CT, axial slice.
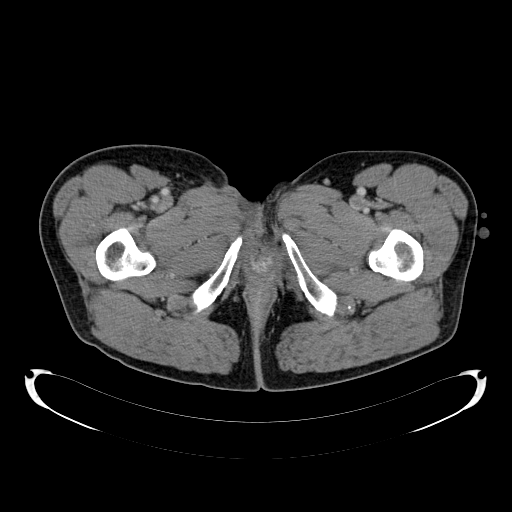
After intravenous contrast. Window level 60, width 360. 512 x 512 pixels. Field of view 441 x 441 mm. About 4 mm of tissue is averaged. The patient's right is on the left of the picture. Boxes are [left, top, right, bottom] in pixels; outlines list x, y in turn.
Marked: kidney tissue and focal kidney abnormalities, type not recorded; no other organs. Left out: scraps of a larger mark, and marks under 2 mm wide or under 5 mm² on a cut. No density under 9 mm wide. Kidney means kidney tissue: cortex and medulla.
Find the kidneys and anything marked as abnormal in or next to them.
No kidney is on this slice, which lies about 21 cm below the level of the kidneys.